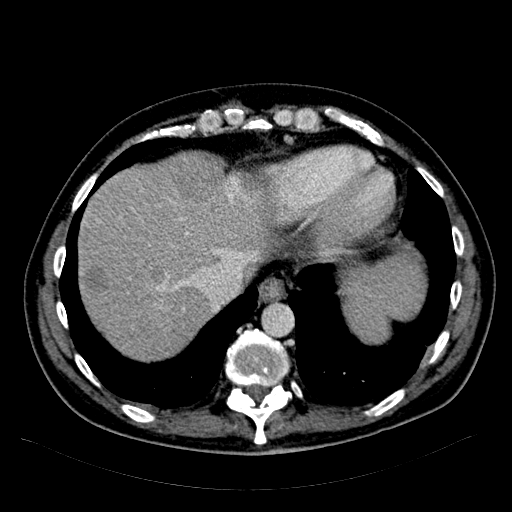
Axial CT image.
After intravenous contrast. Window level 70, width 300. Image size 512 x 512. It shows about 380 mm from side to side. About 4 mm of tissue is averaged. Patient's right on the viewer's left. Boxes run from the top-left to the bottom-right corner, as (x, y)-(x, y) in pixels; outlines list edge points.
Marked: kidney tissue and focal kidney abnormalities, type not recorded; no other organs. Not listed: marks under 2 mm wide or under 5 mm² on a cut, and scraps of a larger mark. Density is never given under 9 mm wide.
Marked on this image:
No kidney is on this slice, which lies roughly 5 cm above the level of the kidneys.